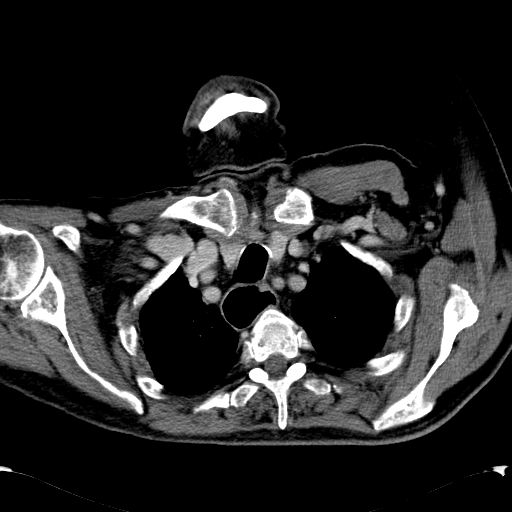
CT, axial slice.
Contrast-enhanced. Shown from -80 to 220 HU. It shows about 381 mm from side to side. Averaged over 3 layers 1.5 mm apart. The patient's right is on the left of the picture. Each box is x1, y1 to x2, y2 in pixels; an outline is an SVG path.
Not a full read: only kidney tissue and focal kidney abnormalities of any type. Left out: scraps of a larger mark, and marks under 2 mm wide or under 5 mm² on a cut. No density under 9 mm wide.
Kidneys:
No kidney is on this slice, which lies about 23 cm above the level of the kidneys.